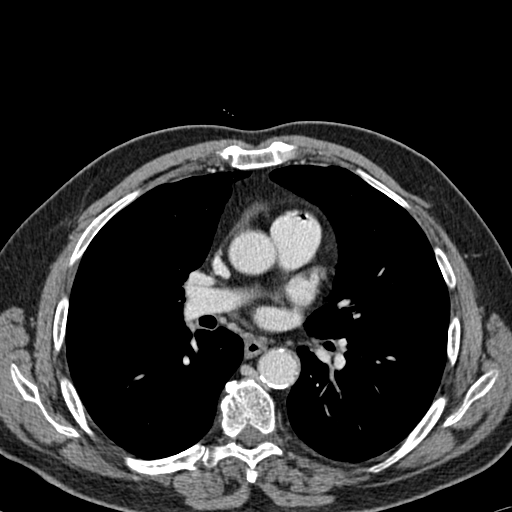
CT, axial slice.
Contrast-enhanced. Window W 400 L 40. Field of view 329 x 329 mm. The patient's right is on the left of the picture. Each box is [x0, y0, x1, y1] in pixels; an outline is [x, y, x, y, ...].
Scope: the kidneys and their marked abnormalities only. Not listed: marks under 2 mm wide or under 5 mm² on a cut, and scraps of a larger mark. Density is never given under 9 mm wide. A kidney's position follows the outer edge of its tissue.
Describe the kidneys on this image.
No kidney is on this slice, which lies about 11 cm above the level of the kidneys.